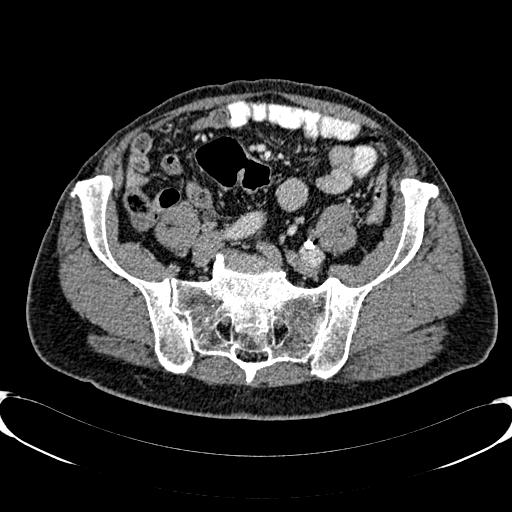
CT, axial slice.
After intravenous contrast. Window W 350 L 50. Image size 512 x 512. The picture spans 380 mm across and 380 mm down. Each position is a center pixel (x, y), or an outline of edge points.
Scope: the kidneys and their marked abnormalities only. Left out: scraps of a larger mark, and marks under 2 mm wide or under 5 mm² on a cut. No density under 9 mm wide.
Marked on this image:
No kidney is on this slice, which lies about 6 cm below the level of the kidneys.